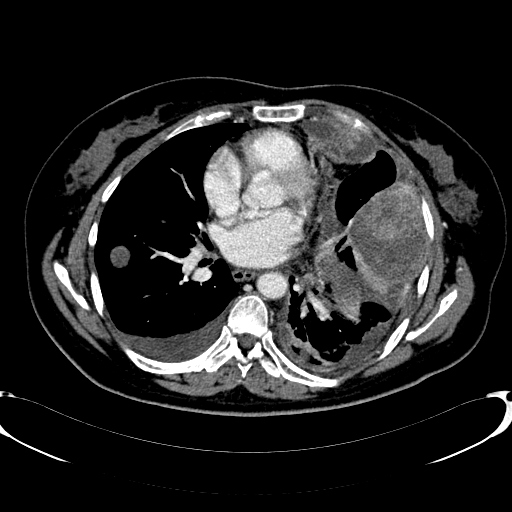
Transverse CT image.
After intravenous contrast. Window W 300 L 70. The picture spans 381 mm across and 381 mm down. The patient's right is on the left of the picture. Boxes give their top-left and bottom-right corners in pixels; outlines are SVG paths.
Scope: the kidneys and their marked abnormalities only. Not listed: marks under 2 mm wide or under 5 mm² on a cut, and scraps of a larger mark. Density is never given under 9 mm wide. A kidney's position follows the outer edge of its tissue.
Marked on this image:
This slice is roughly 10 cm above the level of the kidneys and shows no kidney.